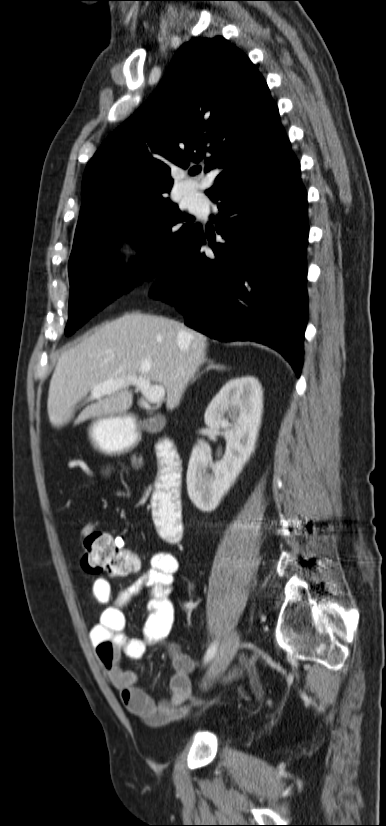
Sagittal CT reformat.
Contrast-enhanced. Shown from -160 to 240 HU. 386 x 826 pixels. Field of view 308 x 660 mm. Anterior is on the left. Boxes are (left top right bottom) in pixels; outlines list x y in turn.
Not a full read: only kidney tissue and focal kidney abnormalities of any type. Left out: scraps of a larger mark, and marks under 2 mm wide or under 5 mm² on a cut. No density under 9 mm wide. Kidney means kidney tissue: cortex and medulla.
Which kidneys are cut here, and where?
Right kidney (184 372 265 515).
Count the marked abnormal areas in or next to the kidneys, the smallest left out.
None.
No lesion is recorded in the right kidney on this cut.